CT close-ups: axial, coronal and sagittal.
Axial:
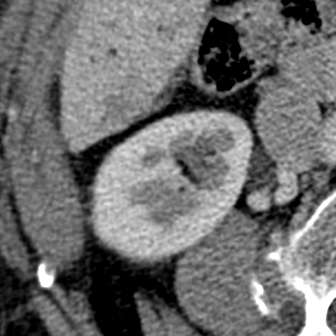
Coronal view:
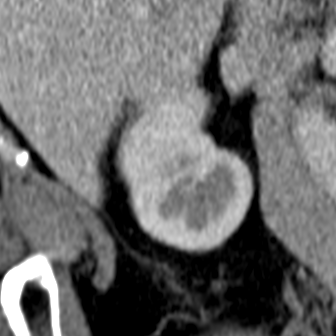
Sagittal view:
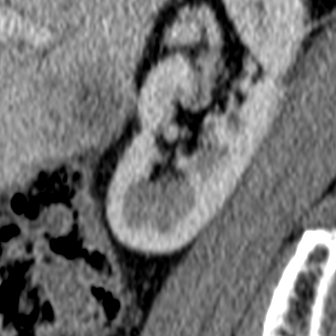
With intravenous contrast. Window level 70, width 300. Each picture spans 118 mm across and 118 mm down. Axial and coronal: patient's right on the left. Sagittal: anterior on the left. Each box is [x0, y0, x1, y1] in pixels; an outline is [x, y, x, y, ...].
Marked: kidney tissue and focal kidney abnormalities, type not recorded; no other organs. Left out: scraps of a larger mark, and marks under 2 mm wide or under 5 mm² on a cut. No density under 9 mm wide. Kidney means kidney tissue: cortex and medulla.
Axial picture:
Right kidney [87, 108, 255, 266]; the slice crosses its lower pole.
No abnormality is recorded in the right kidney on this cut.
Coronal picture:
Right kidney tissue: [117, 82, 255, 257].
No focal abnormality is marked in the right kidney on this image.
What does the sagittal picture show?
Right kidney tissue: [104, 0, 306, 257] (cut off by the picture's edge).
No focal abnormality is marked in the right kidney on this image.